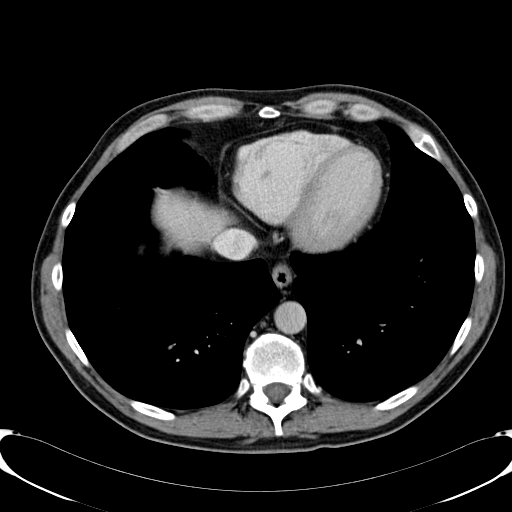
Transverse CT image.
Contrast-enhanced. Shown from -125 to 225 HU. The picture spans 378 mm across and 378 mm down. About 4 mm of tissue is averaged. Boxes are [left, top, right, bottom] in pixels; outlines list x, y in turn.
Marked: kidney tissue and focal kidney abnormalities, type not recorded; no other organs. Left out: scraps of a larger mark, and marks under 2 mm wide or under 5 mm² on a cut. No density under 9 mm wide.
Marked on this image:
This slice is roughly 6 cm above the level of the kidney and shows no kidney.